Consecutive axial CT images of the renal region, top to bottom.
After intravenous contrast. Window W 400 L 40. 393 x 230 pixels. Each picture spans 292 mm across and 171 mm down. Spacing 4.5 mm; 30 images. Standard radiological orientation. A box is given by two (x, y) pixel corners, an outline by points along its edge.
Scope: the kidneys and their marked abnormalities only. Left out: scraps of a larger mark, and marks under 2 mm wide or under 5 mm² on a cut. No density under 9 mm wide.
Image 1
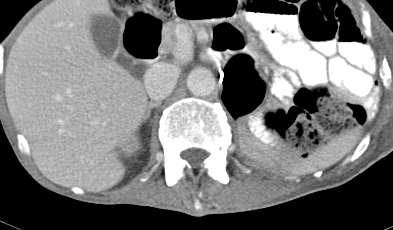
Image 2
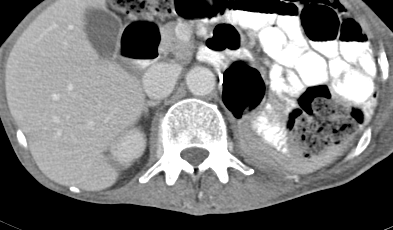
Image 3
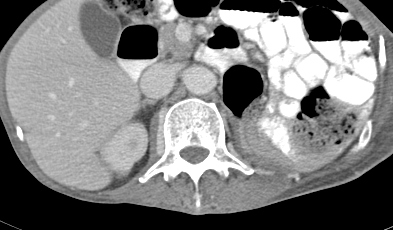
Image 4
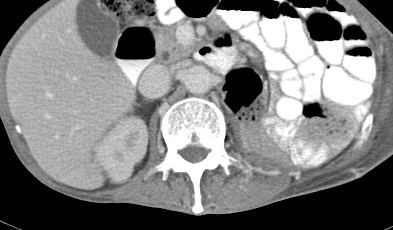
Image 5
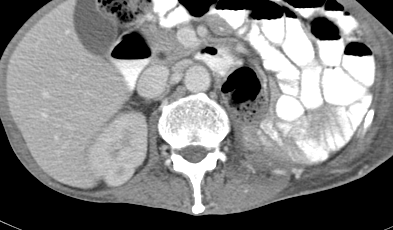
Right kidney: first seen on image 1. On image 2, right kidney (110, 127)-(148, 166). No abnormality is marked on images 1 to 5.
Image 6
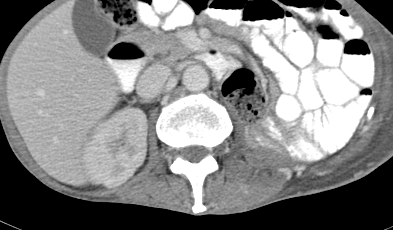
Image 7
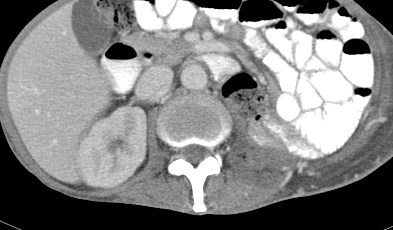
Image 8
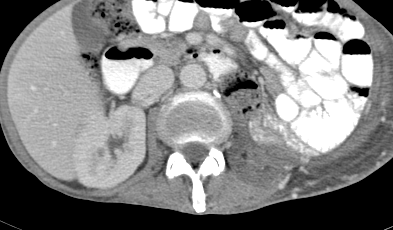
On image 7, right kidney (75, 105)-(149, 190). No abnormality is marked on images 6 to 8.
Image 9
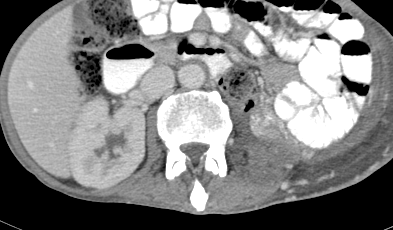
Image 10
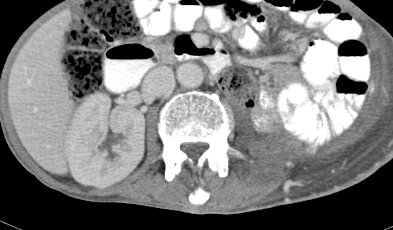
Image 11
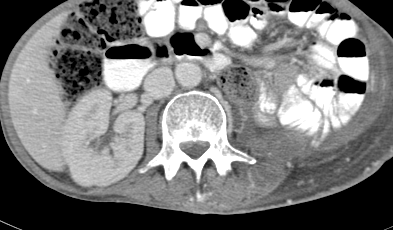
On image 10, right kidney (64, 91)-(147, 190). Images 9 to 11: no abnormality recorded.
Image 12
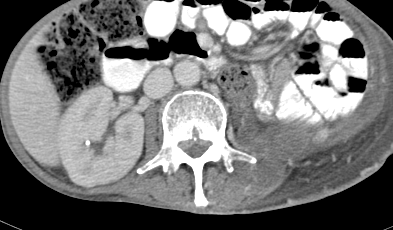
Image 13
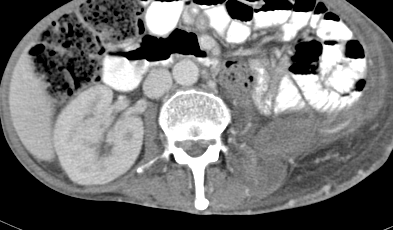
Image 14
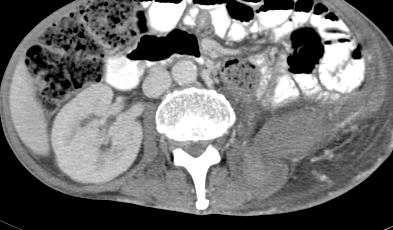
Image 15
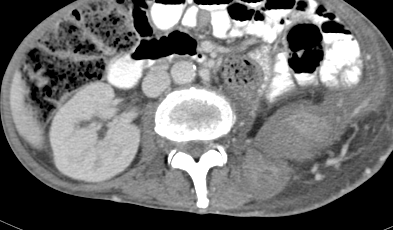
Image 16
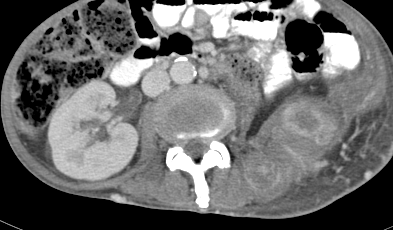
On image 16, right kidney (46, 79)-(140, 183). Images 12 to 16: no abnormality recorded.
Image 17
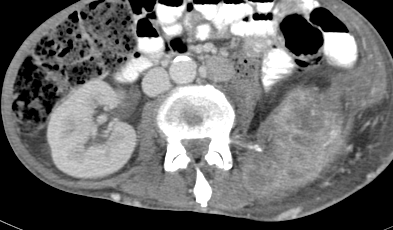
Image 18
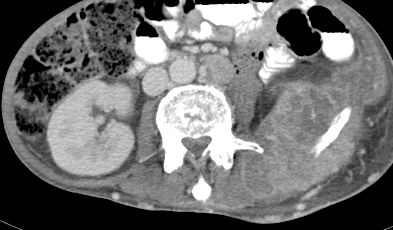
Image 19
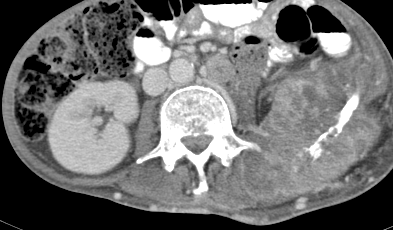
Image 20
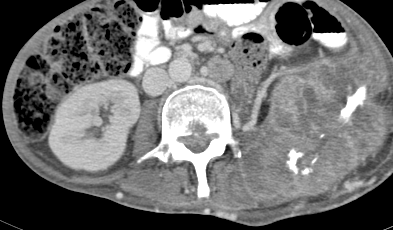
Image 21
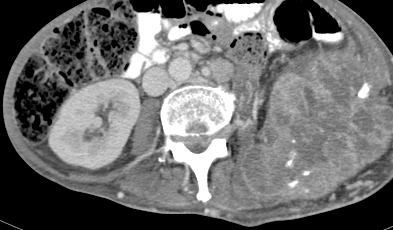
Image 21: right kidney (47, 77)-(142, 171). No abnormality is marked on images 17 to 21.
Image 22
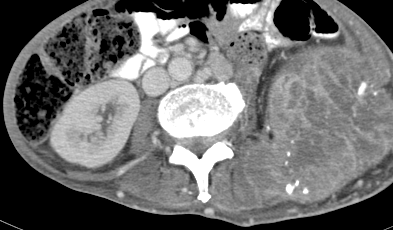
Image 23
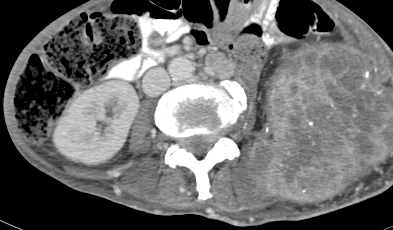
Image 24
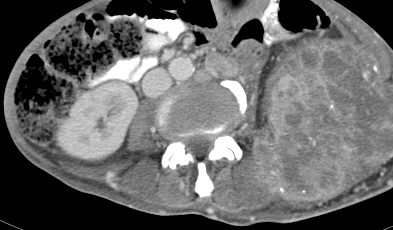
On image 24, right kidney (57, 80)-(140, 160). Images 22 to 24: no abnormality recorded.
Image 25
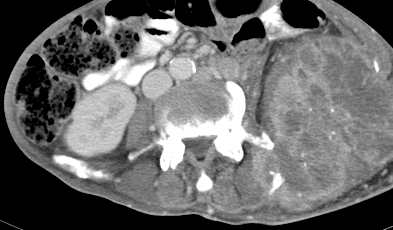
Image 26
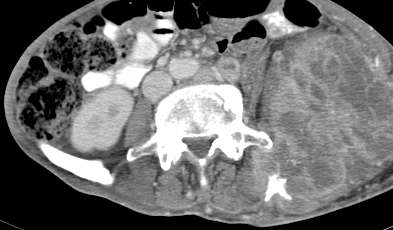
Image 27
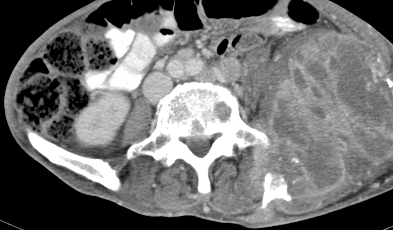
Image 25: right kidney (63, 82)-(138, 158). No abnormality is marked on images 25 to 27.
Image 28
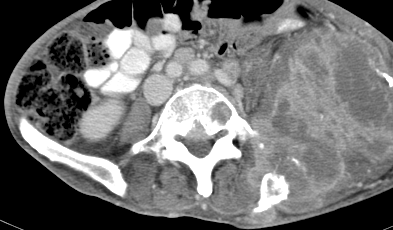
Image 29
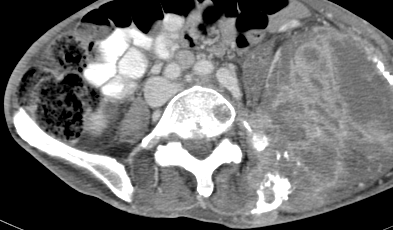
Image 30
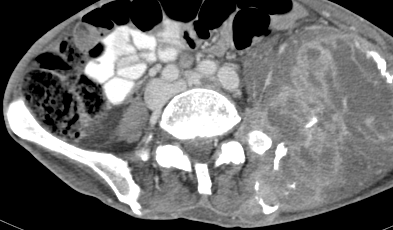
Image 29: right kidney (87, 113)-(108, 134). Images 28 to 30: no abnormality recorded. Right kidney: last seen on image 29.
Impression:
Right kidney: about 13 cm long, about 280 mL of kidney tissue, no marked abnormalities.
There is no left kidney.